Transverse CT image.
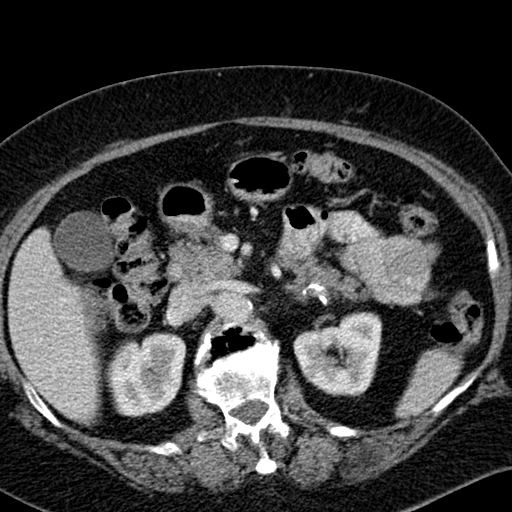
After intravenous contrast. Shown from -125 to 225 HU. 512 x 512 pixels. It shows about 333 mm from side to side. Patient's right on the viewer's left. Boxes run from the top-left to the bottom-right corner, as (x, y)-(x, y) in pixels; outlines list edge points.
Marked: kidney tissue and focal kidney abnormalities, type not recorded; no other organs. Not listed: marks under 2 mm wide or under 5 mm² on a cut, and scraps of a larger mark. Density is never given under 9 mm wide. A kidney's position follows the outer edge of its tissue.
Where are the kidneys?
The right renal parenchyma is at (106, 332)-(188, 418), cut through its upper third. Left kidney tissue: (292, 310)-(383, 397), cut through its upper third.
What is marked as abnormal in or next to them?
Left renal focal lesion, at (308, 365)-(316, 374); seen only at its margin on this cut.
The right kidney shows no marked focal lesion here.